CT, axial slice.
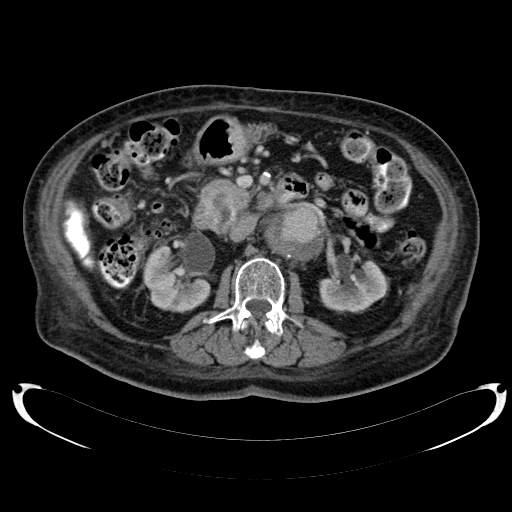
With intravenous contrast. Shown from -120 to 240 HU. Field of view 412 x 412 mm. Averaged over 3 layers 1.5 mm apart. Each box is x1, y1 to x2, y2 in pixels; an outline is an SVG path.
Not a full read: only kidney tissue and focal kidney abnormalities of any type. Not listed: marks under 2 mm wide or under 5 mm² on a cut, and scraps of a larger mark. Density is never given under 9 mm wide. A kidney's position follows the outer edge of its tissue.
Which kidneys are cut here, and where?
The right renal parenchyma is at x1=142 y1=245 x2=211 y2=313, at the level of its interpolar region. The left renal parenchyma is at x1=317 y1=259 x2=390 y2=314, cut through its interpolar region.
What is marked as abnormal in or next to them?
- Abnormality of the right kidney, posterior part, 0.6 x 0.5 cm, at x1=171 y1=298 x2=180 y2=307.